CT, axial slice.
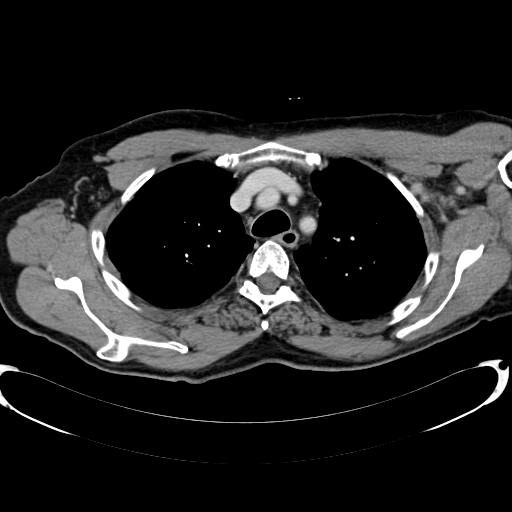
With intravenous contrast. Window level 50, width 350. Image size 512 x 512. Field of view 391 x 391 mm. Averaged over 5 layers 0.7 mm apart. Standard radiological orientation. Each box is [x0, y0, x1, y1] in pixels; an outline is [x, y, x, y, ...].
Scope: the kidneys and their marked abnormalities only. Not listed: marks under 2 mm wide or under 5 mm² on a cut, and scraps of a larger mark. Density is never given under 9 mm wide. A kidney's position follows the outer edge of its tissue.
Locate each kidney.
This slice is about 23 cm above the level of the kidneys and shows no kidney.
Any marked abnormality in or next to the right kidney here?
No.
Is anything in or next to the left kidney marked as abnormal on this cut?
No.